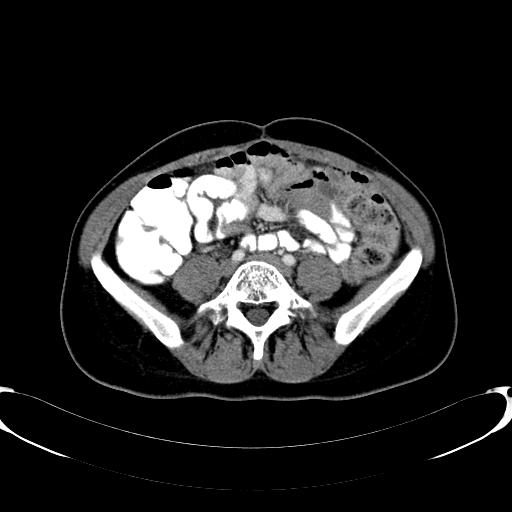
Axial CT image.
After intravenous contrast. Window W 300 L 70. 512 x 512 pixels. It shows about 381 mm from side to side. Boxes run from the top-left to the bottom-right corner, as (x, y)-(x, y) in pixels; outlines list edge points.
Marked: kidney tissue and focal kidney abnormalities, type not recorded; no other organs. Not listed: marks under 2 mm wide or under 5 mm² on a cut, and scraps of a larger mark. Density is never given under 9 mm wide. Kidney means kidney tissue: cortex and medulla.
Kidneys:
The slice lies below the level of the kidneys, by roughly 3 cm; no kidney tissue is cut.